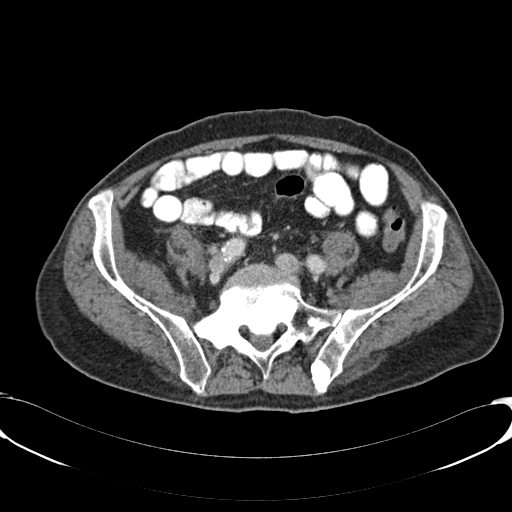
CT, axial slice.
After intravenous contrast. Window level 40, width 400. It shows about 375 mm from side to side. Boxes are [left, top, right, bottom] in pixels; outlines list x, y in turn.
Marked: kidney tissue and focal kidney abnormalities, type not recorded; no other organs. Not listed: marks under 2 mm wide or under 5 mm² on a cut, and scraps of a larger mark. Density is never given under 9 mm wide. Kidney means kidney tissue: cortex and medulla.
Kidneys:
This slice is roughly 8 cm below the level of the kidneys and shows no kidney.